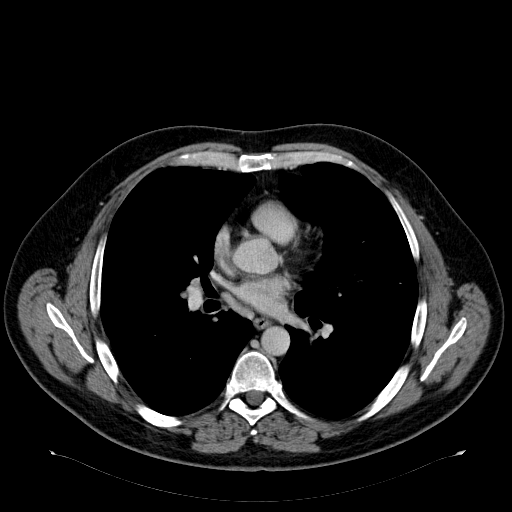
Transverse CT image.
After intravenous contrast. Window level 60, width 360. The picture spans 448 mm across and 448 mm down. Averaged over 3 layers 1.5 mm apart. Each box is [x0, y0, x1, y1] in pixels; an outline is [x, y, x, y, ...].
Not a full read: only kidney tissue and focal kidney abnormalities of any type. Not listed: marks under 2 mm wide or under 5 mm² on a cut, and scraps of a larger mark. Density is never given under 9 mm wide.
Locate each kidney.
No kidney is on this slice, which lies roughly 14 cm above the level of the kidneys.
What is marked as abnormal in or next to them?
None.